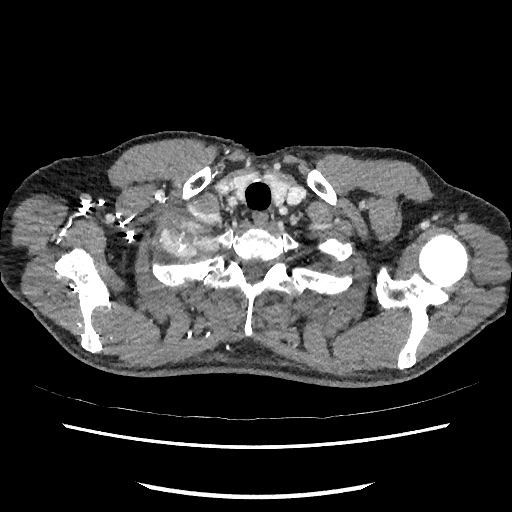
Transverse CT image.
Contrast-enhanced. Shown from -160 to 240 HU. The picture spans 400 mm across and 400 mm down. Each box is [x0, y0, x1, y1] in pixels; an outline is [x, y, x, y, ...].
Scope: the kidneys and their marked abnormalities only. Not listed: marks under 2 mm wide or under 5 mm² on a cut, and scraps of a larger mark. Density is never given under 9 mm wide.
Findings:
No kidney is on this slice, which lies roughly 24 cm above the level of the kidneys.